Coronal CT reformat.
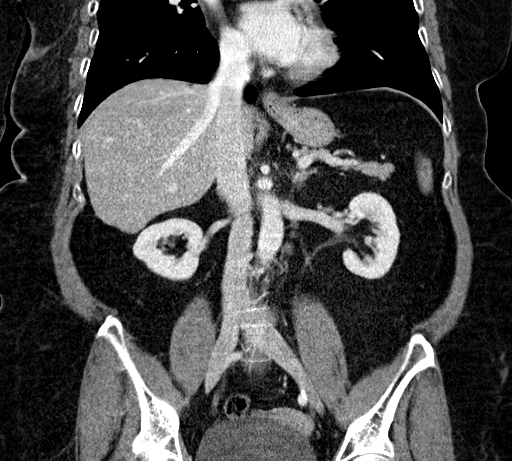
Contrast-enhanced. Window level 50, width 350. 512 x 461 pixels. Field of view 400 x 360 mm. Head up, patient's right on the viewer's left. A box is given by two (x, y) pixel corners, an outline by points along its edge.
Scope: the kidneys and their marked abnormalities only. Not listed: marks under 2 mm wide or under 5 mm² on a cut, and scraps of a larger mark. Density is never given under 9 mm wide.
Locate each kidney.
Right kidney tissue: (132, 217)-(204, 282). Left kidney tissue: (341, 190)-(402, 281).
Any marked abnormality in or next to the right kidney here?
No. No lesion is recorded in the right kidney on this cut.
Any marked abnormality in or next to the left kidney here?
None to list on this cut.